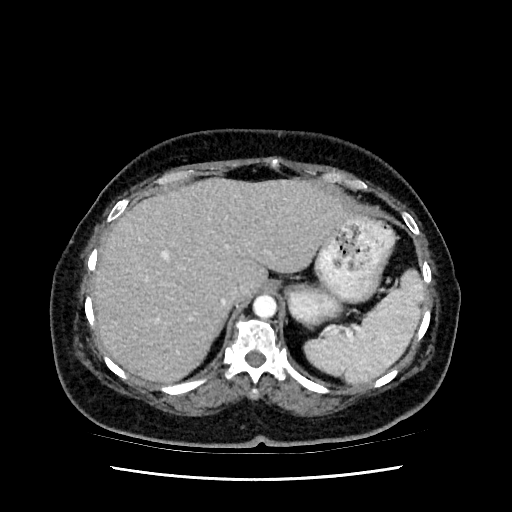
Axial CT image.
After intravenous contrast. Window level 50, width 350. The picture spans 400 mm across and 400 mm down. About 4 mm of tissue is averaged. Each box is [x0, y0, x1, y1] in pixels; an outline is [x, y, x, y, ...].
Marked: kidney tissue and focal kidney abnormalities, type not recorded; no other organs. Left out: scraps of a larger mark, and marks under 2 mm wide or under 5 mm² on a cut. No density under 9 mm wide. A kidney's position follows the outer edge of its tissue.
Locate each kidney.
This slice is less than 3 cm above the level of the kidneys and shows no kidney.
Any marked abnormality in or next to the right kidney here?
No.
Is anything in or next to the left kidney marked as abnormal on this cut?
No.